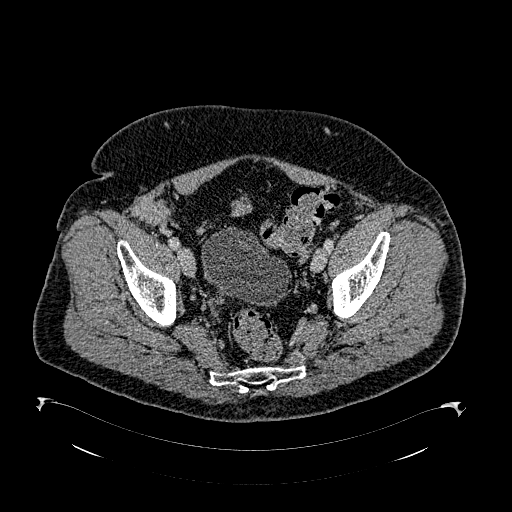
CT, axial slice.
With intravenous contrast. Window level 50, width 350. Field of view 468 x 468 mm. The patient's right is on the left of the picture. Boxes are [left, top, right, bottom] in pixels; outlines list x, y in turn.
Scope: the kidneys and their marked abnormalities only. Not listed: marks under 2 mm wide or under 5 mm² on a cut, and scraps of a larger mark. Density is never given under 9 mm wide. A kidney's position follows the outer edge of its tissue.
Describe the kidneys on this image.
The slice lies below the level of the kidneys, by about 17 cm; no kidney tissue is cut.